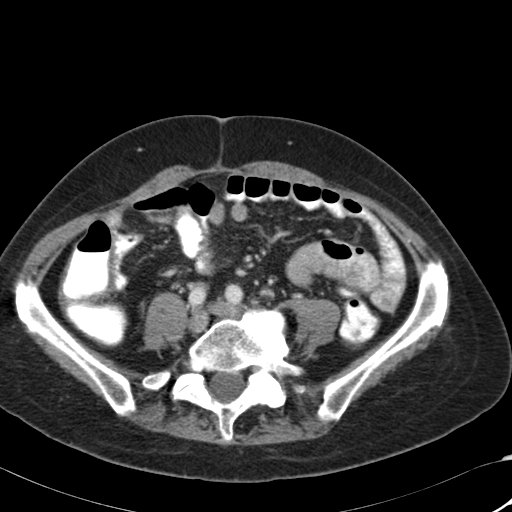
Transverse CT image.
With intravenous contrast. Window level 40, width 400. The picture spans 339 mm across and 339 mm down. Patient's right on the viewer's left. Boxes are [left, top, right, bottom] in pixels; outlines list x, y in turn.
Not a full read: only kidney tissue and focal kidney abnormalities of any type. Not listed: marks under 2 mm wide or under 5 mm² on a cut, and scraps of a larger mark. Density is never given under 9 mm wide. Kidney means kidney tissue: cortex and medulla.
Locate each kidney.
This slice is about 5 cm below the level of the kidney and shows no kidney.
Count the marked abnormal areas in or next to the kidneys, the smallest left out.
None.